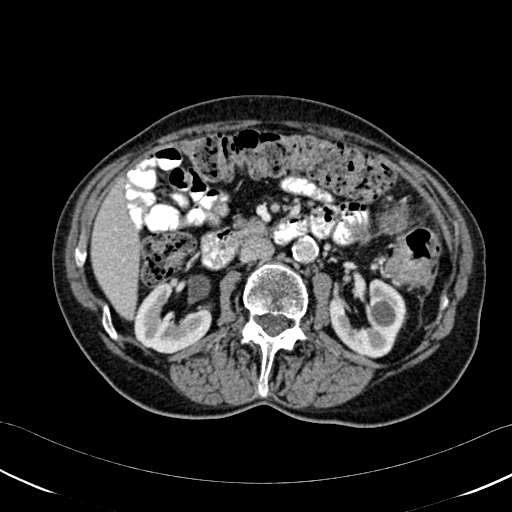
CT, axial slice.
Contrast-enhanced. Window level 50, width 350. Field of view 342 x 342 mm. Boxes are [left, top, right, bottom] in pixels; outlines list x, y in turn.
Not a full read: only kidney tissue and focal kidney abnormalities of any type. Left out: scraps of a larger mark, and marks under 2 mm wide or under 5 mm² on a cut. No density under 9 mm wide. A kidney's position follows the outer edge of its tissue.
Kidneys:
The right renal parenchyma is at [133, 281, 213, 355], at the level of its middle third. The left renal parenchyma is at [329, 278, 408, 360], cut through its middle third.
Lesion of the left kidney, anterolateral part, 19 x 17 mm, at [369, 299, 397, 329]; about 20 HU inside, hypodense to the adjacent parenchyma (135 HU).
No lesion is recorded in the right kidney on this cut.